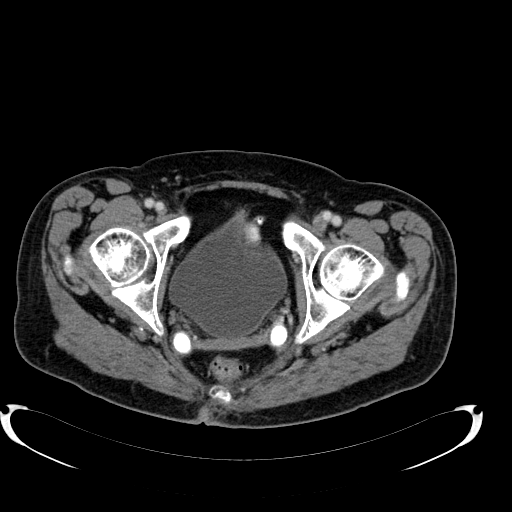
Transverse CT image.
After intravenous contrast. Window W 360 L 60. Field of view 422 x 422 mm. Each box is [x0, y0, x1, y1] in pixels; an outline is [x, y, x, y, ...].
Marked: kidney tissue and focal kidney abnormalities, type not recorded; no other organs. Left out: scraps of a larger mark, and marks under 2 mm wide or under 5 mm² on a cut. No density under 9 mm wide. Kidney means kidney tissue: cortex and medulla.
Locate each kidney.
This slice is roughly 18 cm below the level of the kidneys and shows no kidney.
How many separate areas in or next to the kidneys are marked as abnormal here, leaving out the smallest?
None.